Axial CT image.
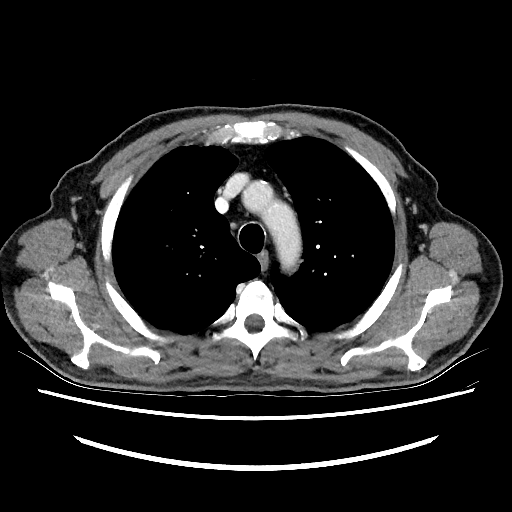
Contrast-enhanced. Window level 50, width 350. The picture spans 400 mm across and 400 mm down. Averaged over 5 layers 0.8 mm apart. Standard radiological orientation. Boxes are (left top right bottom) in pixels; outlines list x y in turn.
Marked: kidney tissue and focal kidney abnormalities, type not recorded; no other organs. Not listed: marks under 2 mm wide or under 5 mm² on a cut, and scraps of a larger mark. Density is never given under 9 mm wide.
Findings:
No kidney is on this slice, which lies about 18 cm above the level of the kidneys.